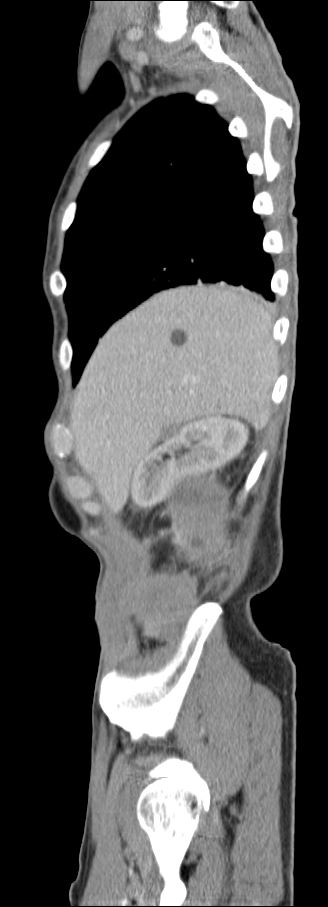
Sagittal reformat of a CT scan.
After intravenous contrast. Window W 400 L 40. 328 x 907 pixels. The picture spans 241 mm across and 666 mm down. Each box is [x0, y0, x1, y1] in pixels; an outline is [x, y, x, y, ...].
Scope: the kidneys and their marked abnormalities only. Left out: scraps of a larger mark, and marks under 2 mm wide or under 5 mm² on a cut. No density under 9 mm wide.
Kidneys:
Right kidney tissue: [129, 415, 251, 512].
No focal abnormality is recorded in the right kidney on this cut.